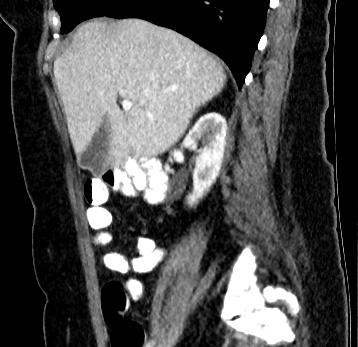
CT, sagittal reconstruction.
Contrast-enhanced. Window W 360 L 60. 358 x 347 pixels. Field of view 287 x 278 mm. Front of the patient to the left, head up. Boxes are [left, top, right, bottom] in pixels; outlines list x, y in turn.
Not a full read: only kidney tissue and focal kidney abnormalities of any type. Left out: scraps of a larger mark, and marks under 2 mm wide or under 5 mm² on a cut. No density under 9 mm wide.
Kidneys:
Right kidney [181, 110, 229, 208].
No focal abnormality is recorded in the right kidney on this cut.